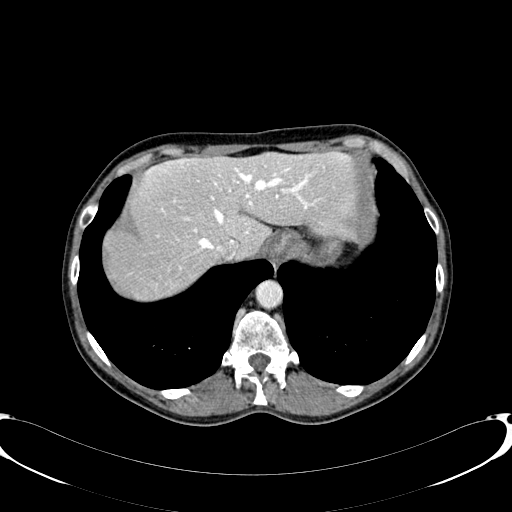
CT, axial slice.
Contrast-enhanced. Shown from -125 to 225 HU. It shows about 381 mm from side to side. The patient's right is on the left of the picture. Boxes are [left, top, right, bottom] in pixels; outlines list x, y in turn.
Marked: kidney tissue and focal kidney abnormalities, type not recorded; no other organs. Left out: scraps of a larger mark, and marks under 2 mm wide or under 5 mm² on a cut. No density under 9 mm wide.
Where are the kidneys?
No kidney is on this slice, which lies less than 3 cm above the level of the kidneys.
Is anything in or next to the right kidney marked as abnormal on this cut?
No.
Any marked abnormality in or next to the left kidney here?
No.